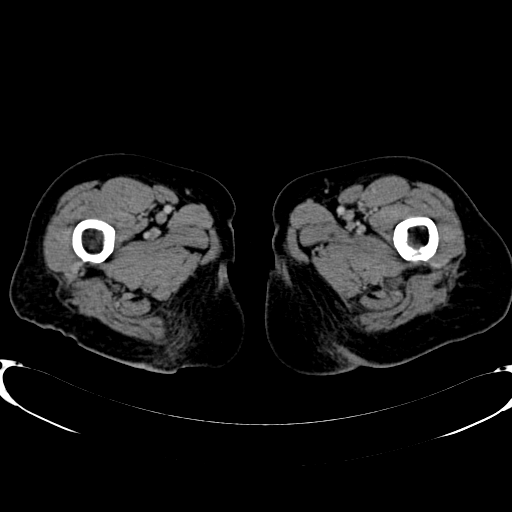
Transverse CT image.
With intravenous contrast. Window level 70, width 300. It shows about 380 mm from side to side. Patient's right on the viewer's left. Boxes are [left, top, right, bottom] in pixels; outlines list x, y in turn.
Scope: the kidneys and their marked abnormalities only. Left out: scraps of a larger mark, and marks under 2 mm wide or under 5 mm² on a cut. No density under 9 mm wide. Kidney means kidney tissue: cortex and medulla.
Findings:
No kidney is on this slice, which lies roughly 24 cm below the level of the kidneys.